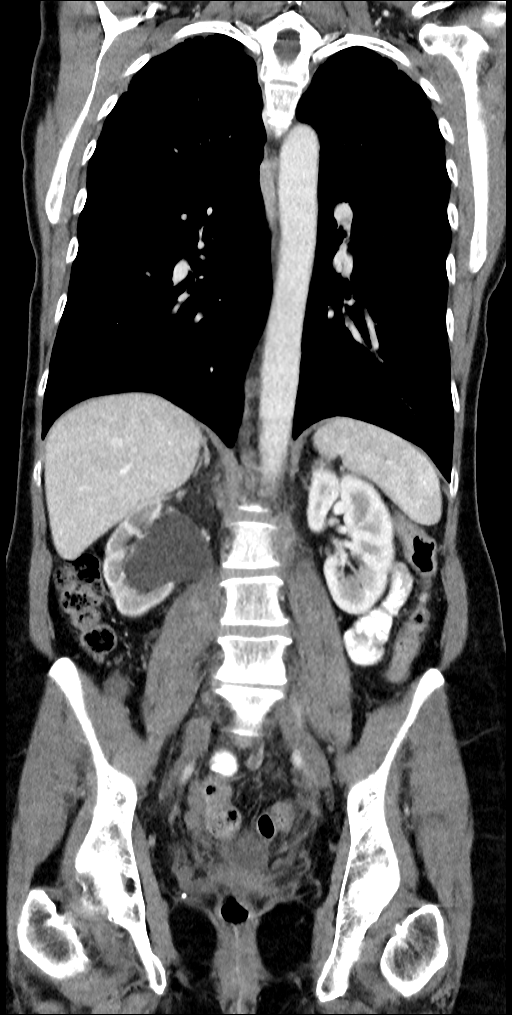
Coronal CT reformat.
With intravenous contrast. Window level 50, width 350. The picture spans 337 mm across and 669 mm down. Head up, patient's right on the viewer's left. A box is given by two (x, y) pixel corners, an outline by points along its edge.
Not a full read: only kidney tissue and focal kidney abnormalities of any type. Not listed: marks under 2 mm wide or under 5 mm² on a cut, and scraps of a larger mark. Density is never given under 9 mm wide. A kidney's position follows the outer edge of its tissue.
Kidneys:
Right kidney (102, 497)-(175, 619). Left kidney tissue: (305, 467)-(396, 617).
No focal abnormality is marked in either kidney on this image.